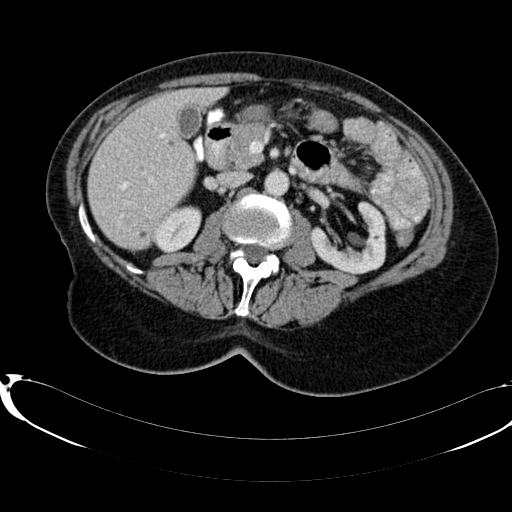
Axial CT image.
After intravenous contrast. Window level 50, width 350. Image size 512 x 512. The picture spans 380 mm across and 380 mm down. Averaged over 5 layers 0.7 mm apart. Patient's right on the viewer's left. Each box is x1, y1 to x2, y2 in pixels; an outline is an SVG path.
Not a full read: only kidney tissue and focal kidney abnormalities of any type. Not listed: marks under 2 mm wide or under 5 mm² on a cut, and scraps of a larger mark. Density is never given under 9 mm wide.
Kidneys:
Right kidney x1=153 y1=204 x2=203 y2=254; the slice crosses its upper pole. Left kidney tissue: x1=311 y1=200 x2=387 y2=276.
No focal abnormality is marked in either kidney on this image.